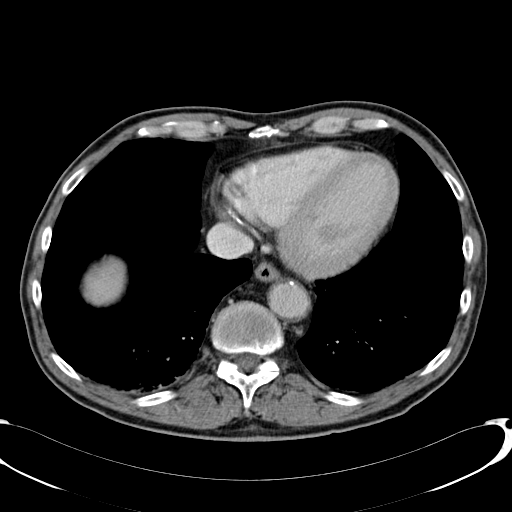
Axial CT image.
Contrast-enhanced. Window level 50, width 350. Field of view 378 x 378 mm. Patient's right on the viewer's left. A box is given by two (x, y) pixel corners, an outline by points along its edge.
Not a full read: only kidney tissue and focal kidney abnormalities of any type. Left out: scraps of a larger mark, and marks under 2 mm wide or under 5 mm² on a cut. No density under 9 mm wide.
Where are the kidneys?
The slice lies above the level of the kidneys, by roughly 6 cm; no kidney tissue is cut.
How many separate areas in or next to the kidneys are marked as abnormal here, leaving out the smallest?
None.